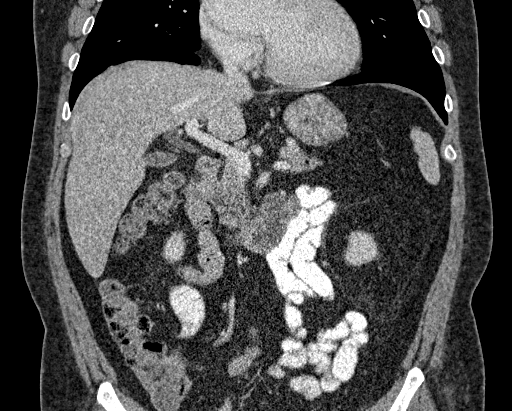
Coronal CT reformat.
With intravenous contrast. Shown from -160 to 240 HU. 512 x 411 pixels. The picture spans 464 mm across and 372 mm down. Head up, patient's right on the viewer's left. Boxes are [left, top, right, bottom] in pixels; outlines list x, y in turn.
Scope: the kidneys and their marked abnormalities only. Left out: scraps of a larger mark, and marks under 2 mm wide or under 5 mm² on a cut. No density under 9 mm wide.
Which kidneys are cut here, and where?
The right renal parenchyma is at [160, 229, 187, 264]. Left kidney [345, 230, 381, 268].
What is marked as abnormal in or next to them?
No focal abnormality is marked in either kidney on this image.